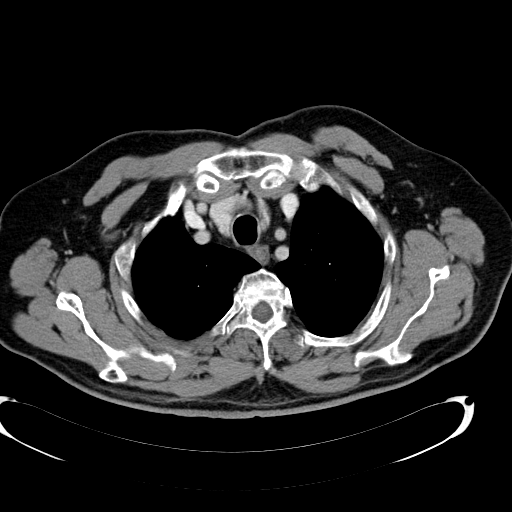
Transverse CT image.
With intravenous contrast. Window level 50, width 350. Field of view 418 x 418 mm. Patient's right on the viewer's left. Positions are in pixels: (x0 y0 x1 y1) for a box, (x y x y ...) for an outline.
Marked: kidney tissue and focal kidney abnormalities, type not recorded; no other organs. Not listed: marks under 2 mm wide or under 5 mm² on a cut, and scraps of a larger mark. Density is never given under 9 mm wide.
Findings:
No kidney is on this slice, which lies about 24 cm above the level of the kidneys.